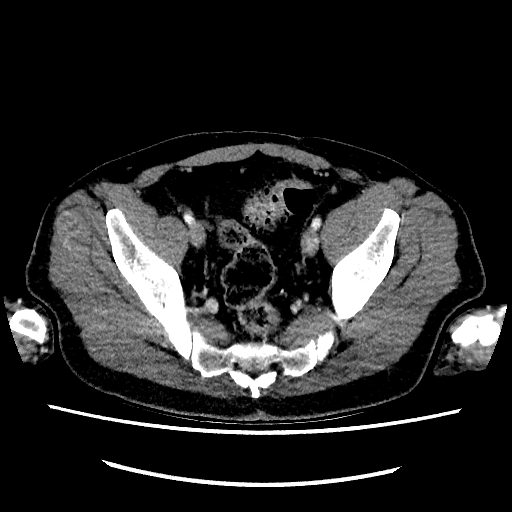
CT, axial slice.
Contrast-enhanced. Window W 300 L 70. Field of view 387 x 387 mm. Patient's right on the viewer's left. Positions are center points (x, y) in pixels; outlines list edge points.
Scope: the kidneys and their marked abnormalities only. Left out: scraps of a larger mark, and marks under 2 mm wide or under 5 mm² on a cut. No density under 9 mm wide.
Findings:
No kidney is on this slice, which lies roughly 13 cm below the level of the kidney.